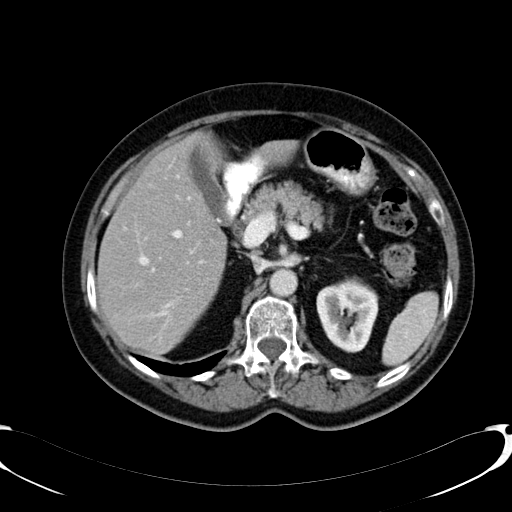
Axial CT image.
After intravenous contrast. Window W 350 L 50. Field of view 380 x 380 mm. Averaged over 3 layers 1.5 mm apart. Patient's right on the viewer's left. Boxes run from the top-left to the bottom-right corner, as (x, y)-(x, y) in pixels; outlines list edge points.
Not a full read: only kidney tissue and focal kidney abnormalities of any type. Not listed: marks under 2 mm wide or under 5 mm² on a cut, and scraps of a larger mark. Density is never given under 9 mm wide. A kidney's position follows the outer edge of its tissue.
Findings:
The right kidney is not seen on this cut. The left renal parenchyma is at (315, 278)-(379, 354).
The left kidney shows no marked focal lesion here.